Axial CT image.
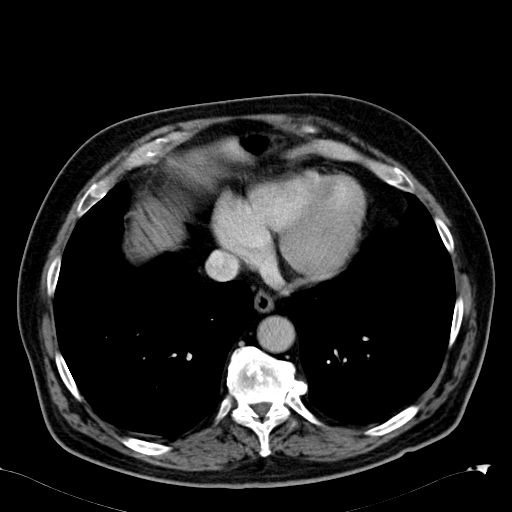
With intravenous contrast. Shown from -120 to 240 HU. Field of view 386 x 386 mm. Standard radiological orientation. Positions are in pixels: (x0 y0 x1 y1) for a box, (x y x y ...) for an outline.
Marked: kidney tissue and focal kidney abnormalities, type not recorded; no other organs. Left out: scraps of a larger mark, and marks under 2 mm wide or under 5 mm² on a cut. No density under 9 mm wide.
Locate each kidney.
No kidney is on this slice, which lies about 9 cm above the level of the kidney.
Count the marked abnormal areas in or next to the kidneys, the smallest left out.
None.